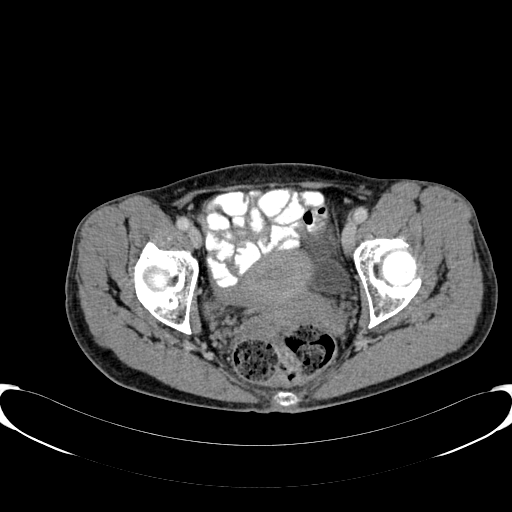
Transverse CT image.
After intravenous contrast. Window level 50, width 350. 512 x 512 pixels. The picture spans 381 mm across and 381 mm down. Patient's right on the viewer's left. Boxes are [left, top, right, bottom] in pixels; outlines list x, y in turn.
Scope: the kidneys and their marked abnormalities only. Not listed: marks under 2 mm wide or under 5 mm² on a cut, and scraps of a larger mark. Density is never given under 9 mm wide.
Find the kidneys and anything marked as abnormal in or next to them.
No kidney is on this slice, which lies about 12 cm below the level of the kidneys.